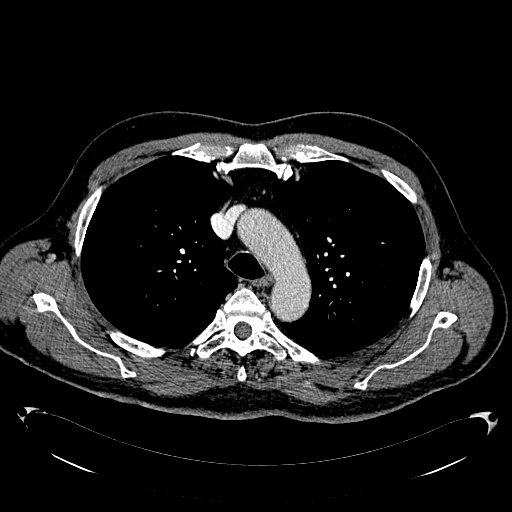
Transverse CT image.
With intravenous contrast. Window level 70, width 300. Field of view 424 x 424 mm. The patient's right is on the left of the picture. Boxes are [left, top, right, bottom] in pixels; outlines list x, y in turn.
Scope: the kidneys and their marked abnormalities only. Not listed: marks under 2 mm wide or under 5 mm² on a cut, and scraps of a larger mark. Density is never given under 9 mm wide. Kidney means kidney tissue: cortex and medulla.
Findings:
No kidney is on this slice, which lies roughly 20 cm above the level of the kidney.